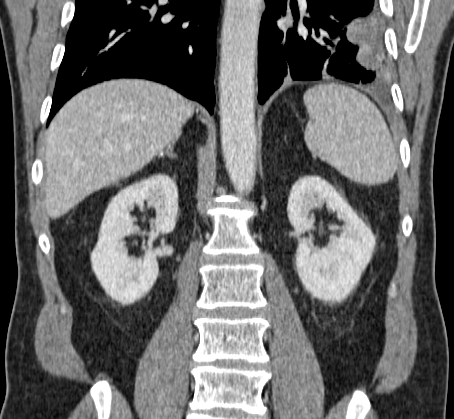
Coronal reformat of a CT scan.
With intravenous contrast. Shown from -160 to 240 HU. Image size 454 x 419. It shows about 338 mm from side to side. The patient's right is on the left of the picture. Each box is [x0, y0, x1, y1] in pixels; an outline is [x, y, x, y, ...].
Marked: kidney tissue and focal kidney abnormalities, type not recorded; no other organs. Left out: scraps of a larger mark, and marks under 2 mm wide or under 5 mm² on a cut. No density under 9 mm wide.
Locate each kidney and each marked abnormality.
Right kidney [89, 171, 181, 306]. The left renal parenchyma is at [285, 173, 378, 302].
No focal abnormality is marked in either kidney on this image.